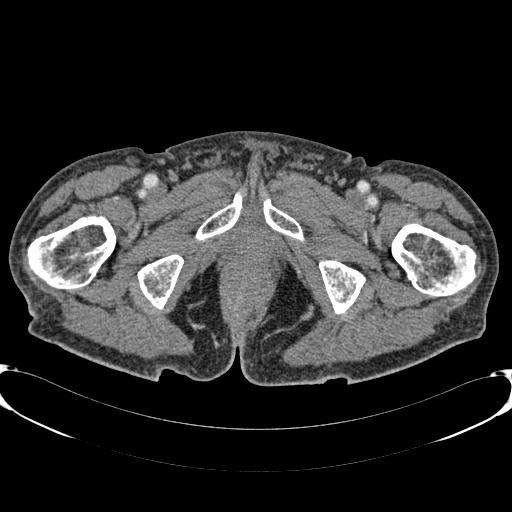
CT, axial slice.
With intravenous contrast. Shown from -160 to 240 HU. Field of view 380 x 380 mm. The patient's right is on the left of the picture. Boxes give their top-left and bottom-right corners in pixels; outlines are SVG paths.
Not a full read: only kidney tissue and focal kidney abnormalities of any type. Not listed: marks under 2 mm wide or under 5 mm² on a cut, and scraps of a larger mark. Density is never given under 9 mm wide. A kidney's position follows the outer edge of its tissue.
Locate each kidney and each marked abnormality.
The slice lies below the level of the kidneys, by about 24 cm; no kidney tissue is cut.